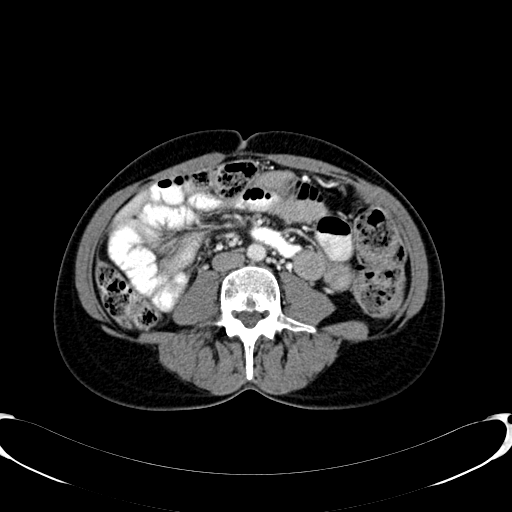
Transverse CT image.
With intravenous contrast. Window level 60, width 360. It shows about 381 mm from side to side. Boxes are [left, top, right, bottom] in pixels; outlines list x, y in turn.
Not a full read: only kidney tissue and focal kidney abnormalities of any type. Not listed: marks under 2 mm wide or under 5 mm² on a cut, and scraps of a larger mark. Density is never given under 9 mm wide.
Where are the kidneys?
This slice is less than 3 cm below the level of the kidneys and shows no kidney.
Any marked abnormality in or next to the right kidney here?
No.
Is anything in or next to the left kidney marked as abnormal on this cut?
No.